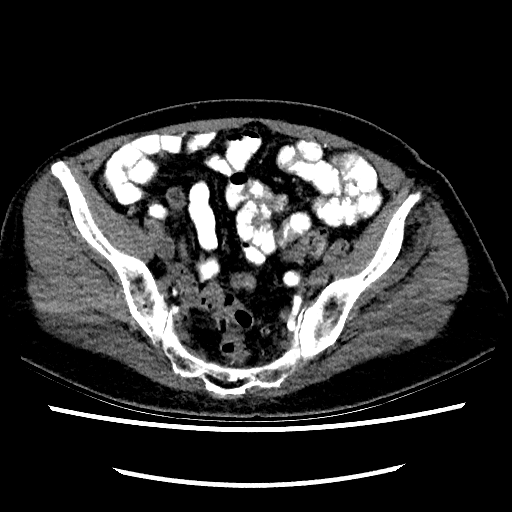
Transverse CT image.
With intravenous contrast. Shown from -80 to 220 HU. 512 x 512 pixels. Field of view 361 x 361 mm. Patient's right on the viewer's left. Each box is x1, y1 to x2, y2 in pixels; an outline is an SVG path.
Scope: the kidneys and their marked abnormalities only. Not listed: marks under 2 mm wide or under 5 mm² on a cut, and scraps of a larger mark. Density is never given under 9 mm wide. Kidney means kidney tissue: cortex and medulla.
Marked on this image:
No kidney is on this slice, which lies roughly 7 cm below the level of the kidneys.